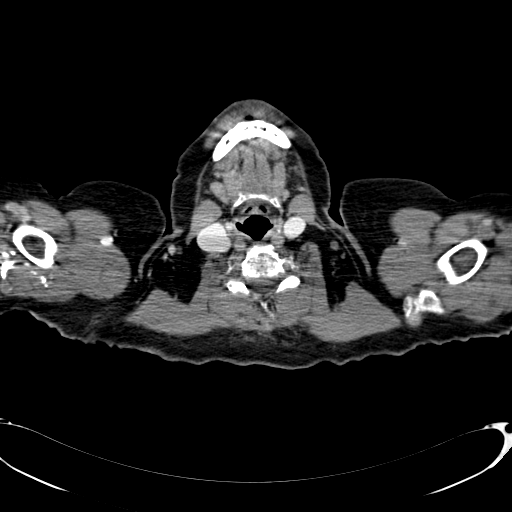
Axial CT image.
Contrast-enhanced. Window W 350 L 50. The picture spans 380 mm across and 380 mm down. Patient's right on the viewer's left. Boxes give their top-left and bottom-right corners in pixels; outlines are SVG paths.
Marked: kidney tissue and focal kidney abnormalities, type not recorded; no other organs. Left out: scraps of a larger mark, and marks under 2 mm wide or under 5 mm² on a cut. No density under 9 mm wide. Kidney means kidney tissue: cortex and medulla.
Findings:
This slice is roughly 30 cm above the level of the kidneys and shows no kidney.